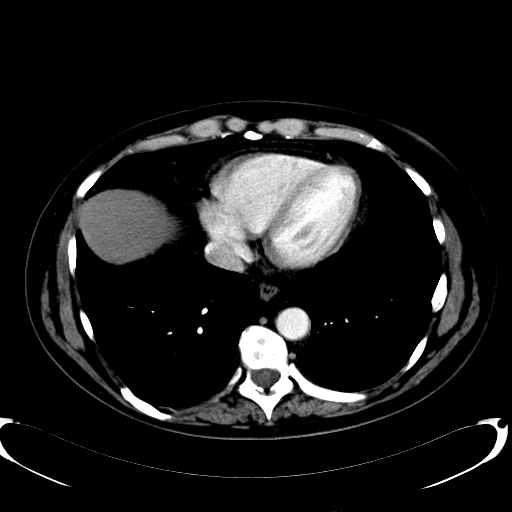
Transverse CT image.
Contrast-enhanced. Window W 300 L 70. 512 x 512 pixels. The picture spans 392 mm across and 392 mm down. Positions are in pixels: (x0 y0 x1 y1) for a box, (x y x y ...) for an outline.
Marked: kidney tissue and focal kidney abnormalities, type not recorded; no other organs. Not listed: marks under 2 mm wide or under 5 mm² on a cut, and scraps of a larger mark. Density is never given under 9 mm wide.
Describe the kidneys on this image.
The slice lies above the level of the kidneys, by roughly 9 cm; no kidney tissue is cut.